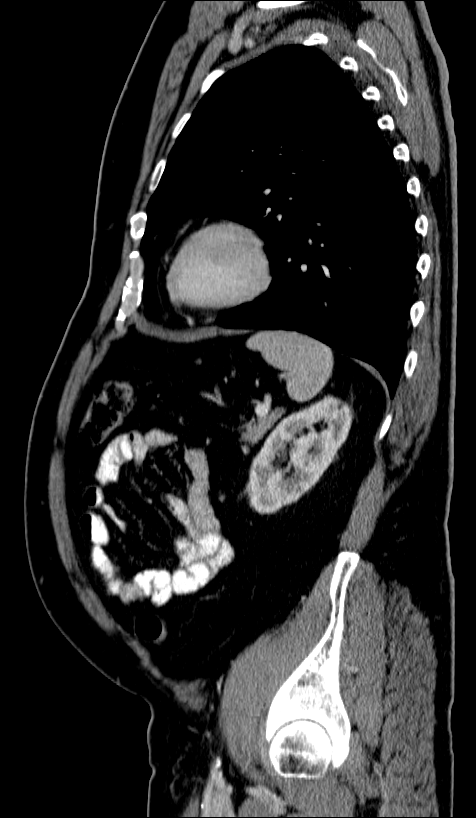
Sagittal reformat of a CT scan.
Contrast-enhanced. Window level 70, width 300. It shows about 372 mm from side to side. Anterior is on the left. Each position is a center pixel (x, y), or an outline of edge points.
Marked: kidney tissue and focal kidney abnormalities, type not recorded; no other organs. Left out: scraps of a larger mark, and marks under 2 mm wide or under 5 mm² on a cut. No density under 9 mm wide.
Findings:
Left kidney tissue: outline (328, 396) (339, 400) (352, 412) (351, 425) (349, 428) (349, 433) (346, 441) (340, 448) (337, 455) (333, 458) (332, 463) (320, 480) (298, 501) (292, 505) (286, 506) (278, 512) (271, 515) (262, 515) (257, 513) (250, 505) (247, 489) (253, 462) (260, 449) (264, 445) (267, 437) (286, 417) (292, 415) (305, 406).
| Finding and side | Description | Size on this cut | Attenuation | Position |
|---|---|---|---|---|
| focal abnormality, left kidney | under 5 mm on this cut | - | - | center (307, 463) |
| focal abnormality, left kidney | seen only at its margin on this cut | - | - | center (335, 457) |